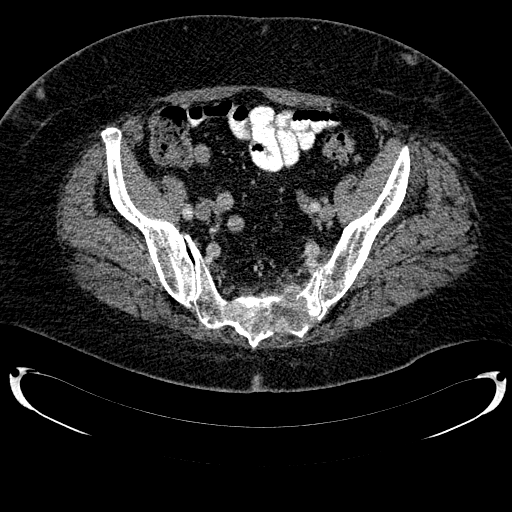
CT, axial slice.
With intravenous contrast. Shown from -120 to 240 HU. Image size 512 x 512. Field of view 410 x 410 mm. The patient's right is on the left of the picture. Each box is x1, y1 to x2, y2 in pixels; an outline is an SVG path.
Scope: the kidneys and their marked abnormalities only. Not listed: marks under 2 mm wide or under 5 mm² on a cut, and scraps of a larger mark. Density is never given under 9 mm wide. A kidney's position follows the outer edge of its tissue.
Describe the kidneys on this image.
This slice is roughly 9 cm below the level of the kidney and shows no kidney.